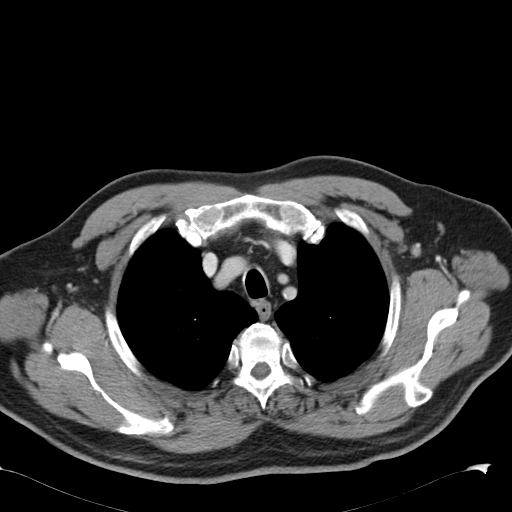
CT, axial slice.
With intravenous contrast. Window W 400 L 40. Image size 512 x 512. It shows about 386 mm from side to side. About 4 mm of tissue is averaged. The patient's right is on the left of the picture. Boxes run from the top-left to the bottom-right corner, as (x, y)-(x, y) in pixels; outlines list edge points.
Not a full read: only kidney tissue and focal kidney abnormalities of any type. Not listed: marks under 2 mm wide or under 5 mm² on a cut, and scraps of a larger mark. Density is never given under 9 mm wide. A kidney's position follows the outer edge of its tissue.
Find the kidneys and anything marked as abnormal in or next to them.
This slice is roughly 27 cm above the level of the kidney and shows no kidney.